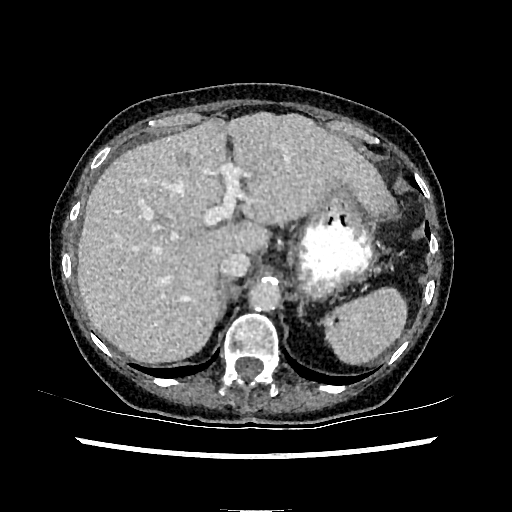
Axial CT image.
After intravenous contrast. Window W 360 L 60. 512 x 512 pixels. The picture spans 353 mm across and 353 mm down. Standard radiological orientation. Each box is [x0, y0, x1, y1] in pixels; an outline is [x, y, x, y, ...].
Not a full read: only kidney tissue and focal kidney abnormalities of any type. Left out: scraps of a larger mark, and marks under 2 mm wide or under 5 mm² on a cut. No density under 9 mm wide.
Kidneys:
This slice is less than 3 cm above the level of the kidneys and shows no kidney.